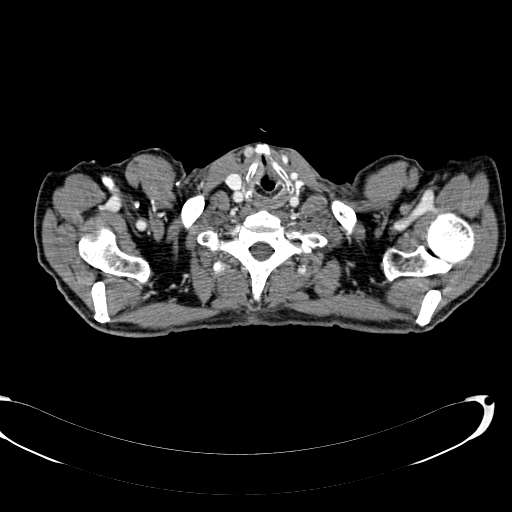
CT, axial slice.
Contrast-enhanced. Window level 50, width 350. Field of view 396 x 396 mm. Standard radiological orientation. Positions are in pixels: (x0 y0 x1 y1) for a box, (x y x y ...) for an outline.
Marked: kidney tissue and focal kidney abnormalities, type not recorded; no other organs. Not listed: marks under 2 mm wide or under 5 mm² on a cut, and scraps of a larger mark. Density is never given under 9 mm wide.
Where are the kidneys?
The slice lies above the level of the kidney, by about 27 cm; no kidney tissue is cut.
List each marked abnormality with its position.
None.